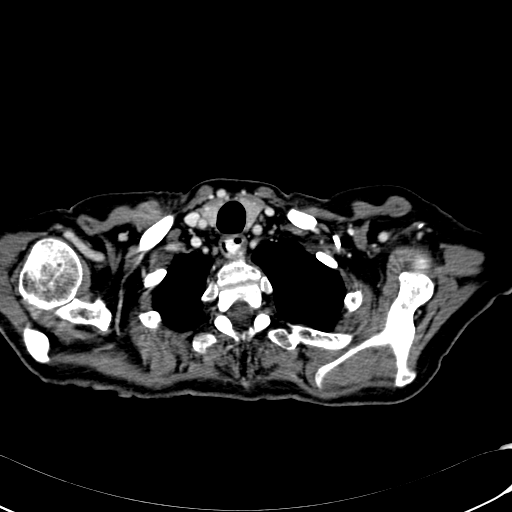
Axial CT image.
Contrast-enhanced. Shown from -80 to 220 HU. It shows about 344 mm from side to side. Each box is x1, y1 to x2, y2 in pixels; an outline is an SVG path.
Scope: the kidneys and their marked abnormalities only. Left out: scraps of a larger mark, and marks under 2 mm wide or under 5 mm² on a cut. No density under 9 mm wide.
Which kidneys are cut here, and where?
This slice is roughly 22 cm above the level of the kidneys and shows no kidney.
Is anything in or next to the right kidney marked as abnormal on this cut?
No.
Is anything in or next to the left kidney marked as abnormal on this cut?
No.